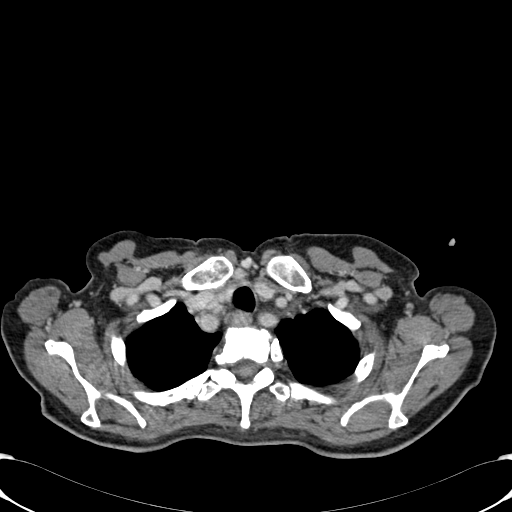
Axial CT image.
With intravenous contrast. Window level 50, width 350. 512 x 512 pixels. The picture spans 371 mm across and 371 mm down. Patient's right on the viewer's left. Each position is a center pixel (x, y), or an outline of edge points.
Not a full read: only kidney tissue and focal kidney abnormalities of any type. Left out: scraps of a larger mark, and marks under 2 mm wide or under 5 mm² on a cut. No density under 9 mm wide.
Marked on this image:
The slice lies above the level of the kidneys, by roughly 27 cm; no kidney tissue is cut.